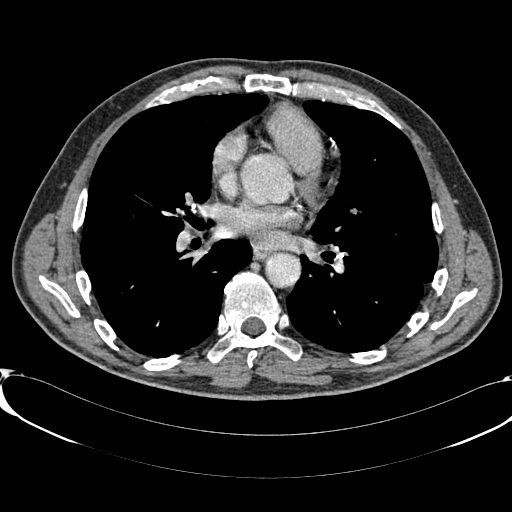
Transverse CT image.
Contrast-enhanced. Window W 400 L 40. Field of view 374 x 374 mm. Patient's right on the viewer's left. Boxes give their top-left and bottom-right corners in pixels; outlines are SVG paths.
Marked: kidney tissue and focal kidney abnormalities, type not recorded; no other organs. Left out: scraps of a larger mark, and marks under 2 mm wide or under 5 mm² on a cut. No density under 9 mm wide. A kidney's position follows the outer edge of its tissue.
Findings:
This slice is roughly 11 cm above the level of the kidneys and shows no kidney.